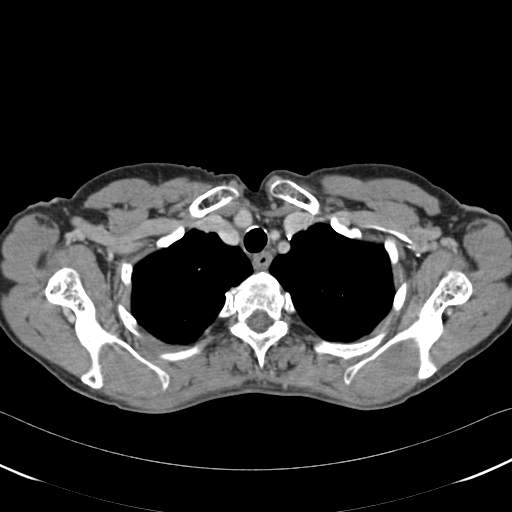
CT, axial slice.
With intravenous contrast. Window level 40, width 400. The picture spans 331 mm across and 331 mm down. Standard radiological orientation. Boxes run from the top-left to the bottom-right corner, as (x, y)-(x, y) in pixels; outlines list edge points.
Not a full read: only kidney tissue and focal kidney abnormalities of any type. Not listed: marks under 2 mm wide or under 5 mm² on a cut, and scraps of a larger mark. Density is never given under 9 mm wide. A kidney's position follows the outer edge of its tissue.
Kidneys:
The slice lies above the level of the kidneys, by roughly 22 cm; no kidney tissue is cut.